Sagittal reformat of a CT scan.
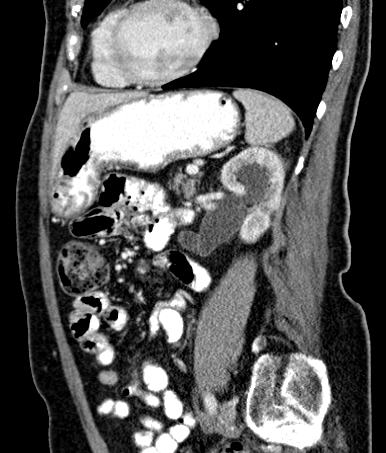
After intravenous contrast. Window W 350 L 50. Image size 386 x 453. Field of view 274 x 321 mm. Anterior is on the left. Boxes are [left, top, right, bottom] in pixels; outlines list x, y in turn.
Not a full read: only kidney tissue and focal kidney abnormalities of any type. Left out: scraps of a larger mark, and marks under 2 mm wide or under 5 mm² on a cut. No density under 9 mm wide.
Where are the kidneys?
Left kidney [219, 145, 286, 244].
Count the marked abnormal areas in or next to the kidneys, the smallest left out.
None.
No focal abnormality is recorded in the left kidney on this cut.